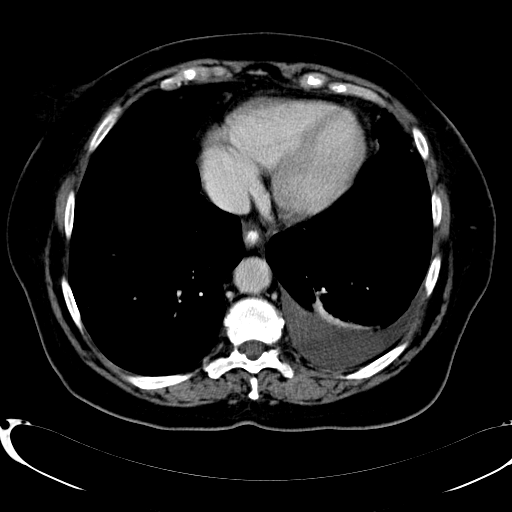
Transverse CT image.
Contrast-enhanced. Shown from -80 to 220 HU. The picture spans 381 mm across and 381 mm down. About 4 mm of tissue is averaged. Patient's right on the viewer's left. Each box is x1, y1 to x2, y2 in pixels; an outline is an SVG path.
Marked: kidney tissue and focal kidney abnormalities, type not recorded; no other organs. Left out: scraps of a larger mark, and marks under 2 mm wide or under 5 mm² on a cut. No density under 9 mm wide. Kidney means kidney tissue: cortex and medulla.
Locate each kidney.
No kidney is on this slice, which lies roughly 5 cm above the level of the kidneys.
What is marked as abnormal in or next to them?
None.